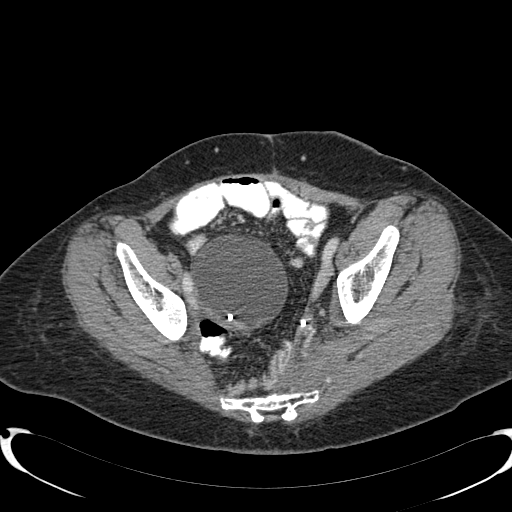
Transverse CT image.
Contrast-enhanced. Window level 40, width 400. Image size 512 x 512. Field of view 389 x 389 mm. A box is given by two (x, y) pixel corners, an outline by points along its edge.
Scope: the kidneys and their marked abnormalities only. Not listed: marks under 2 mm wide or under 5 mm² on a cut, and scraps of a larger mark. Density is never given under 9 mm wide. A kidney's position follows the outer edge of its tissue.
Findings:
The slice lies below the level of the kidneys, by roughly 13 cm; no kidney tissue is cut.